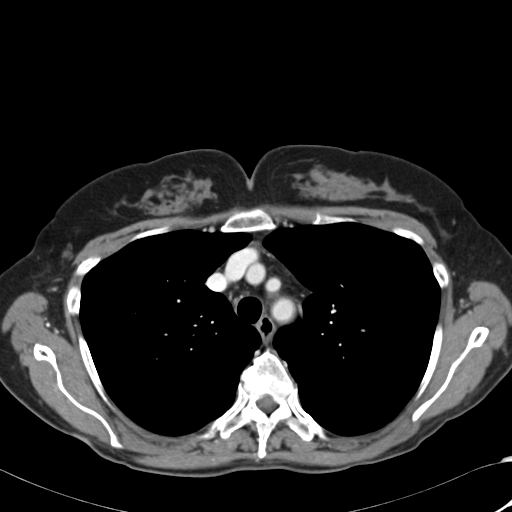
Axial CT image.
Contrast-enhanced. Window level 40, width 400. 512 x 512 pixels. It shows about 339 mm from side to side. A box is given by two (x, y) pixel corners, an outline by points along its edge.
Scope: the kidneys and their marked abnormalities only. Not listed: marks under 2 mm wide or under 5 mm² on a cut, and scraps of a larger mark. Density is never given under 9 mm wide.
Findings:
This slice is about 20 cm above the level of the kidney and shows no kidney.